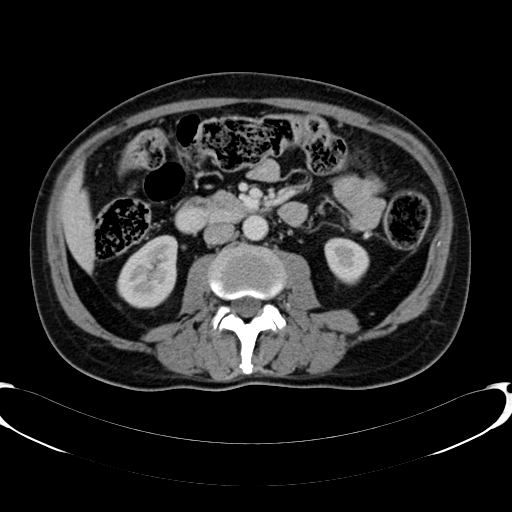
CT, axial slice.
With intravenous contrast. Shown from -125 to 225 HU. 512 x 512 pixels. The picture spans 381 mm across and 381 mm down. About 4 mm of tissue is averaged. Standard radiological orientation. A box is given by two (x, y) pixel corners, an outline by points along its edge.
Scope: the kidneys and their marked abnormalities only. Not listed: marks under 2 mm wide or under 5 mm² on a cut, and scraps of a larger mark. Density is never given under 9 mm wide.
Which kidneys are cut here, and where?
The right renal parenchyma is at (116, 233)-(180, 310). Left kidney (323, 236)-(372, 287), at the level of its lower third.
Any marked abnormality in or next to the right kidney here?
No. The right kidney shows no marked abnormality here.
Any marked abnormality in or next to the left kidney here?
No. No abnormality is recorded in the left kidney on this cut.